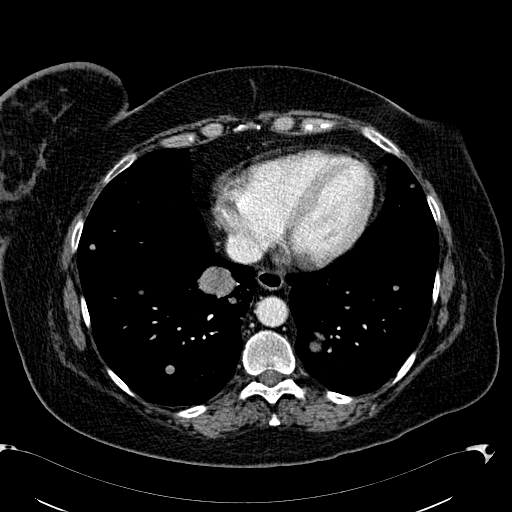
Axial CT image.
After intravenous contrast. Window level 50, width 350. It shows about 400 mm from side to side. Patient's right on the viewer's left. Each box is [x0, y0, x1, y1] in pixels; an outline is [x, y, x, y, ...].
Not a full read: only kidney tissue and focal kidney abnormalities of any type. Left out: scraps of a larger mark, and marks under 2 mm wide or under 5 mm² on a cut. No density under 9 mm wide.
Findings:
The slice lies above the level of the kidneys, by roughly 6 cm; no kidney tissue is cut.